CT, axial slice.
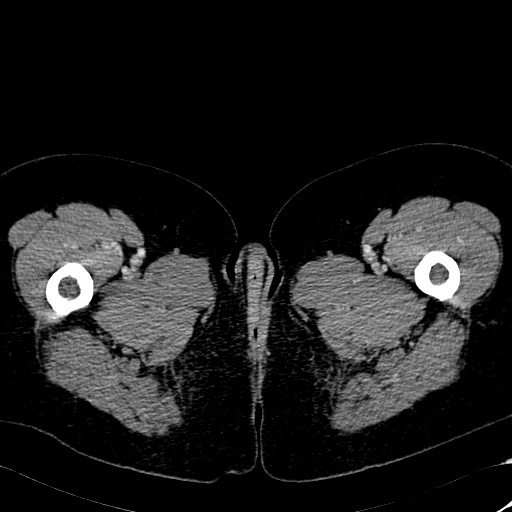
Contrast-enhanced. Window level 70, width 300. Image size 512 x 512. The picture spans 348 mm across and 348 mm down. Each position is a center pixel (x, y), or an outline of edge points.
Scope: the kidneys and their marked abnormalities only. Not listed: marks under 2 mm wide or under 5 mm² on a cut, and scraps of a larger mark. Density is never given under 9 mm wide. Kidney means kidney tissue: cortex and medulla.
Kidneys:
This slice is roughly 21 cm below the level of the kidneys and shows no kidney.